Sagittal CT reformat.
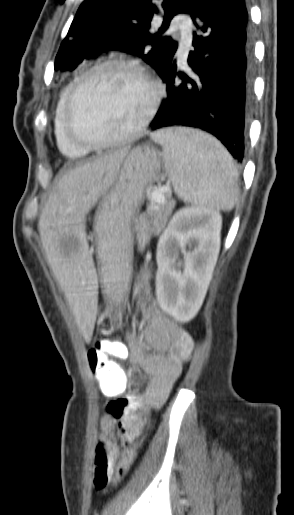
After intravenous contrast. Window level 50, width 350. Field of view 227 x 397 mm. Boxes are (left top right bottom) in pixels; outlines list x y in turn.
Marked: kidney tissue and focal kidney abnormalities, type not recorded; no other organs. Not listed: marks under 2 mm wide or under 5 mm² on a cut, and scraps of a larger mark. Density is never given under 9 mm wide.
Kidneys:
Left kidney tissue: (153 205 224 325).